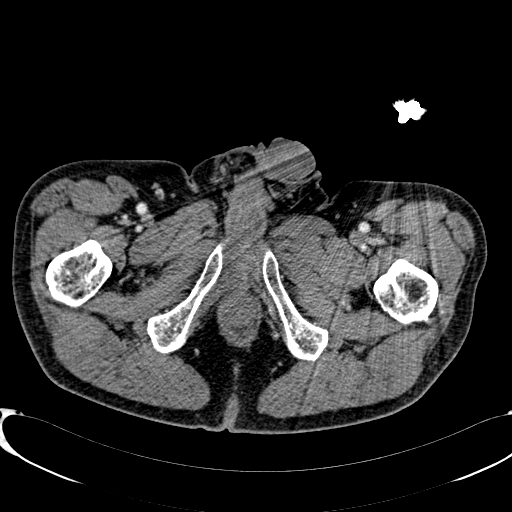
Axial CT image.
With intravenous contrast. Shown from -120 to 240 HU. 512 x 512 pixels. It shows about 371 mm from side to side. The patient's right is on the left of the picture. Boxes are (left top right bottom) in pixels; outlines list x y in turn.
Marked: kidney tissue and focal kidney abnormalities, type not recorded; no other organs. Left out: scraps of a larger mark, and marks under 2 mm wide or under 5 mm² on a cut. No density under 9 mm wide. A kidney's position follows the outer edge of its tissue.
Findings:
This slice is roughly 23 cm below the level of the kidneys and shows no kidney.